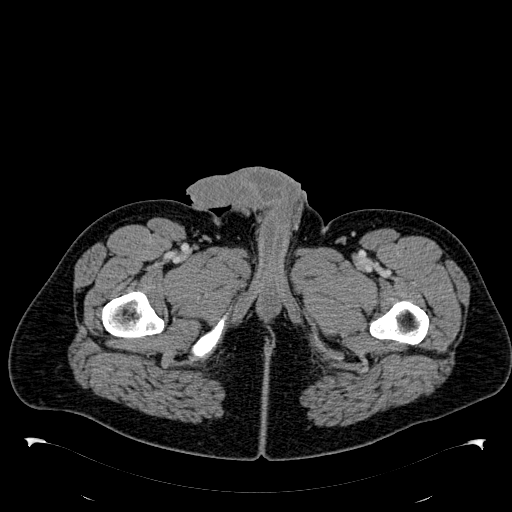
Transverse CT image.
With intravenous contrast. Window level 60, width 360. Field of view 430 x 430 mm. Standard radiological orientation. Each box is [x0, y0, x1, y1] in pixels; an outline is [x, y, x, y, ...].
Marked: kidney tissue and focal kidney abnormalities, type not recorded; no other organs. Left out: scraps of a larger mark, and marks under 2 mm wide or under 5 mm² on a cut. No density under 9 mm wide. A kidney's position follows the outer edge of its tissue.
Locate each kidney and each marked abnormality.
The slice lies below the level of the kidneys, by roughly 27 cm; no kidney tissue is cut.